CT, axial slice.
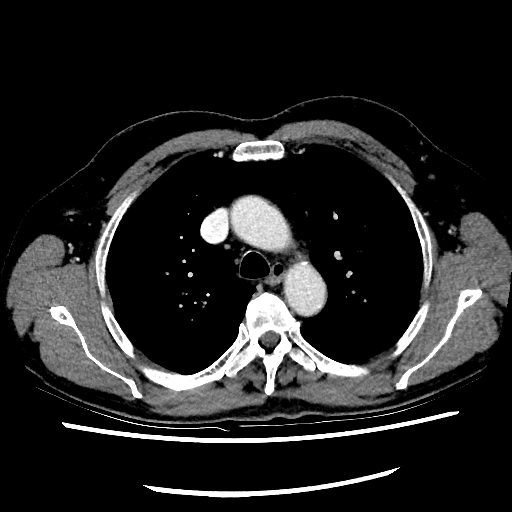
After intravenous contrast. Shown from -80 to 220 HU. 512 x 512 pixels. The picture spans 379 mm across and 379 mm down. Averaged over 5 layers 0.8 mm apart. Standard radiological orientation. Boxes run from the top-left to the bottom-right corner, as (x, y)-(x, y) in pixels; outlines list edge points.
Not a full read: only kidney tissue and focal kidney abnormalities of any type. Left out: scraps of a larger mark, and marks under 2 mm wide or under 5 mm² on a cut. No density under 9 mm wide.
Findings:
This slice is about 20 cm above the level of the kidneys and shows no kidney.